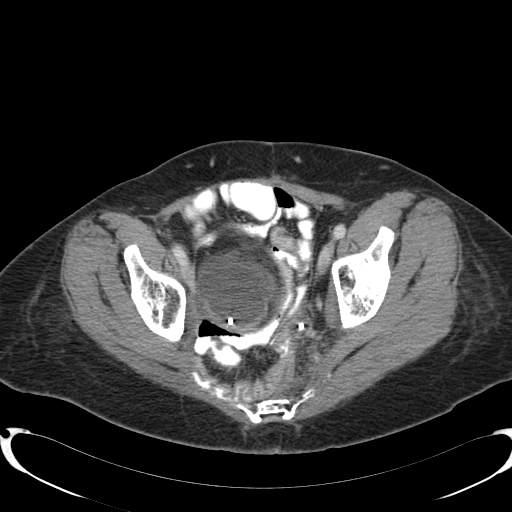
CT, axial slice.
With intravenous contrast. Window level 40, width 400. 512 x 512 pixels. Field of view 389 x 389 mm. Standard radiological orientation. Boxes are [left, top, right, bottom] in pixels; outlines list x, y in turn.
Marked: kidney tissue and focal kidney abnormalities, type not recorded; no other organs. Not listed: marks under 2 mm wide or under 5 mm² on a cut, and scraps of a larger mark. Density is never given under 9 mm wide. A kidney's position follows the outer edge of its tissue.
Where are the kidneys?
The slice lies below the level of the kidneys, by about 15 cm; no kidney tissue is cut.
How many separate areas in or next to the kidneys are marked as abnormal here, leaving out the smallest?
None.